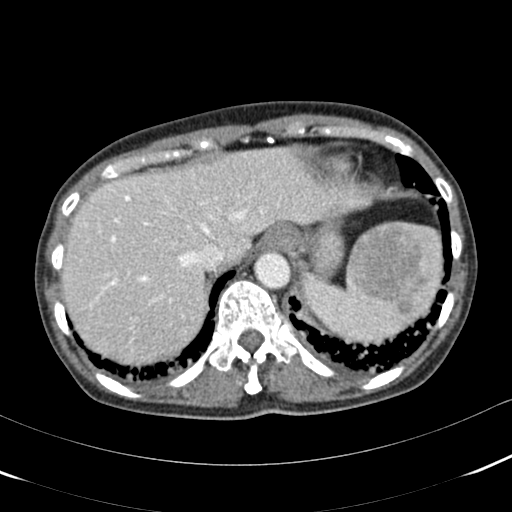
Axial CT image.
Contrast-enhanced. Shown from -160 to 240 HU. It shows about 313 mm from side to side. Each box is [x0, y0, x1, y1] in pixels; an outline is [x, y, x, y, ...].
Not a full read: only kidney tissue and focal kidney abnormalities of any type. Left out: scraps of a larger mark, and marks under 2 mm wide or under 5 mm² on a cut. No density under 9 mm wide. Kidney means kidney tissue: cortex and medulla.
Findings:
The slice lies above the level of the kidneys, by less than 3 cm; no kidney tissue is cut.